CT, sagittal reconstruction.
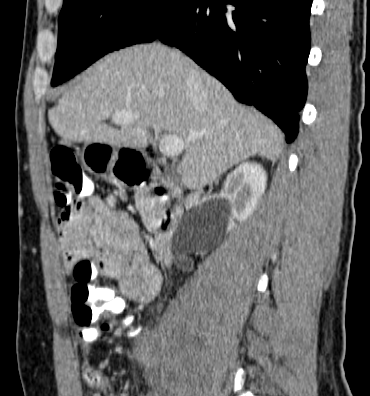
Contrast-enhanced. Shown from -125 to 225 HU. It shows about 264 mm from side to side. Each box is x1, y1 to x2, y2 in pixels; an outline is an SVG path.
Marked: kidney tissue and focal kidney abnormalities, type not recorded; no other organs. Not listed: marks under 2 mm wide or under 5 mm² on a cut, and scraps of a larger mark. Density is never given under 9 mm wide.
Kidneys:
Right kidney tissue: outline M244 162H254L256 164H259L264 170L266 178L263 191L252 212L245 219H242L233 214L232 207L229 204L225 195L222 193V189L228 175L237 166Z.
No focal abnormality is marked in the right kidney on this image.